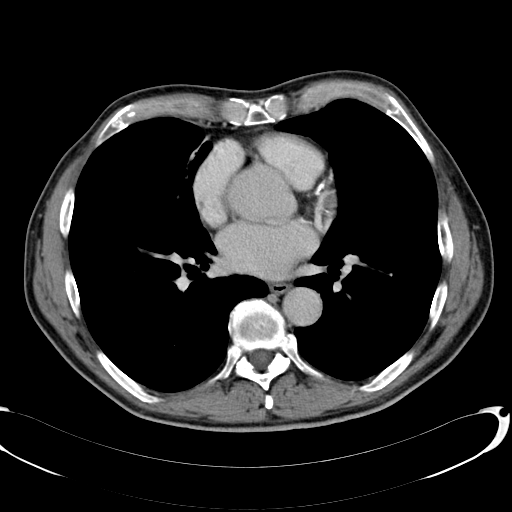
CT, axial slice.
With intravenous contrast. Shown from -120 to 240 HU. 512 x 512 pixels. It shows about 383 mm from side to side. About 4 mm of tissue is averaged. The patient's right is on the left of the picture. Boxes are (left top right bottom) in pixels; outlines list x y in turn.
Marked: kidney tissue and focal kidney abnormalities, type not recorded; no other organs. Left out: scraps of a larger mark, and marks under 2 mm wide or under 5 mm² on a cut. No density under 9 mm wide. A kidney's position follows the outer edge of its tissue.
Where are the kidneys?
The slice lies above the level of the kidneys, by about 13 cm; no kidney tissue is cut.
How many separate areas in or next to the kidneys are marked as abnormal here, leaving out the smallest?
None.